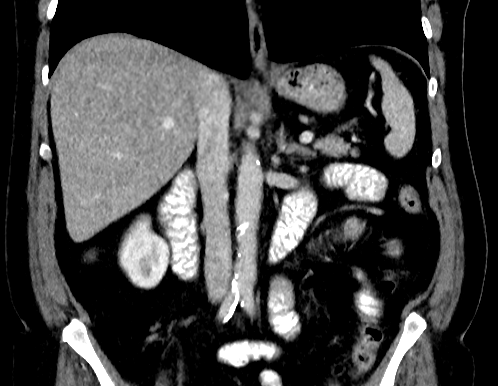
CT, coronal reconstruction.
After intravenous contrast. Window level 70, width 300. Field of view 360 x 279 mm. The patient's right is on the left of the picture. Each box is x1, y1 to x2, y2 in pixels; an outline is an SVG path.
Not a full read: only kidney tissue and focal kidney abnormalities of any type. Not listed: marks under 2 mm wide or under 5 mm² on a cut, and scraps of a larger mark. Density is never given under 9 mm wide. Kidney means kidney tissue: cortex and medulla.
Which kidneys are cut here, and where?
Right kidney x1=117 y1=215 x2=170 y2=289. No left kidney on this image.
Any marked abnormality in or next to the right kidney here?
No. The right kidney shows no marked focal lesion here.
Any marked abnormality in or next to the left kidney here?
No.